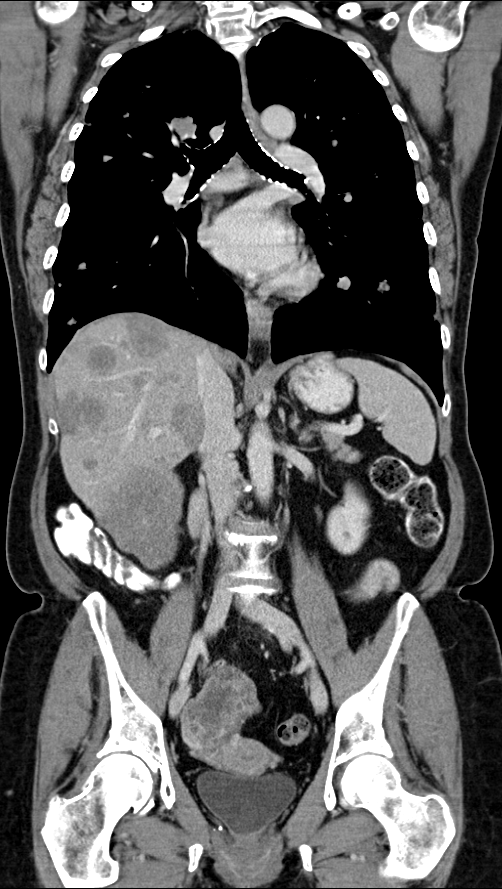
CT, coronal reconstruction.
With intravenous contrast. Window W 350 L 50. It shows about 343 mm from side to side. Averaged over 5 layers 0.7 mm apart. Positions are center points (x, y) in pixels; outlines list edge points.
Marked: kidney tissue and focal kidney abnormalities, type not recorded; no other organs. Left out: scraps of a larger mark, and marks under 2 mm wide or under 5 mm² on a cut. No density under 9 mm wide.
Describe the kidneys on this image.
The right kidney is not seen on this cut. Left kidney tissue: outline (347, 485) (362, 492) (362, 497) (366, 505) (366, 514) (364, 518) (364, 525) (366, 532) (364, 534) (363, 541) (360, 546) (351, 554) (345, 555) (330, 541) (329, 518) (332, 509) (335, 506) (342, 503) (346, 498) (345, 486).
The left kidney shows no marked focal lesion here.